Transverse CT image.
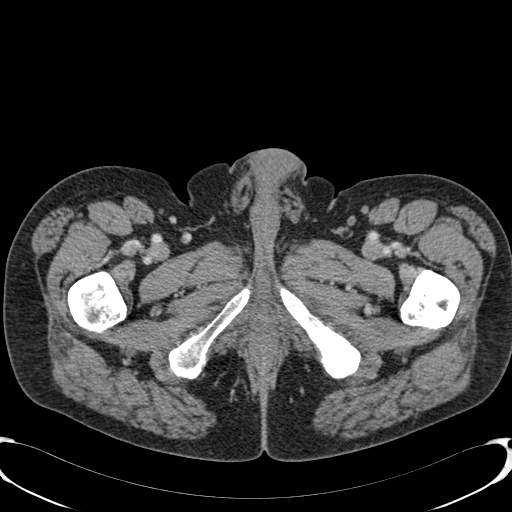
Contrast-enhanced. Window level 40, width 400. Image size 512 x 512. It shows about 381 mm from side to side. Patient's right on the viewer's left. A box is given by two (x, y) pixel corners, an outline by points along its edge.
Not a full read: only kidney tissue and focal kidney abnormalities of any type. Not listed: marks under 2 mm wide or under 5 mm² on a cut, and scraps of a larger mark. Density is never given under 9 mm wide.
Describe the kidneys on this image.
No kidney is on this slice, which lies roughly 23 cm below the level of the kidneys.